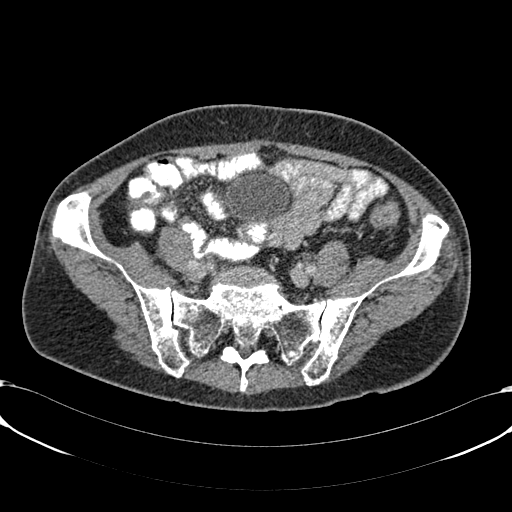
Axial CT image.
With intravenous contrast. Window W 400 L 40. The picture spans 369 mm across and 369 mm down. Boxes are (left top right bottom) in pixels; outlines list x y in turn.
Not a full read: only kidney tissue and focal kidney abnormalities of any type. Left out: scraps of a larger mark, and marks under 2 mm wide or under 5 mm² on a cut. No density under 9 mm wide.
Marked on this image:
No kidney is on this slice, which lies about 8 cm below the level of the kidneys.